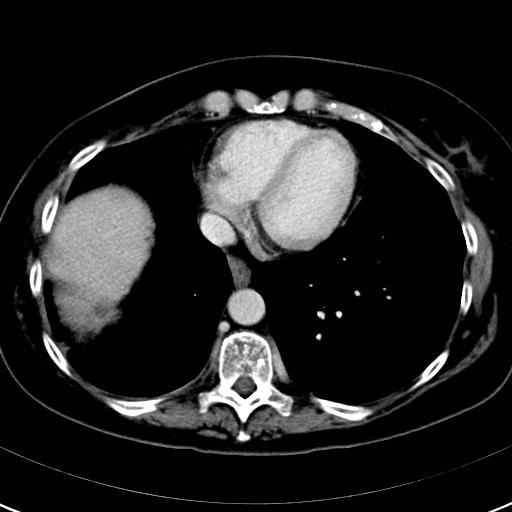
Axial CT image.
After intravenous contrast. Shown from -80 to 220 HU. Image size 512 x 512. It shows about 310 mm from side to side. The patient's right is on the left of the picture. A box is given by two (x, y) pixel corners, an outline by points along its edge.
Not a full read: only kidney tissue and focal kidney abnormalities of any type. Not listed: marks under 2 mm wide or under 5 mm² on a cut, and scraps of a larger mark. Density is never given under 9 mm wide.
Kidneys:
The slice lies above the level of the kidneys, by roughly 6 cm; no kidney tissue is cut.